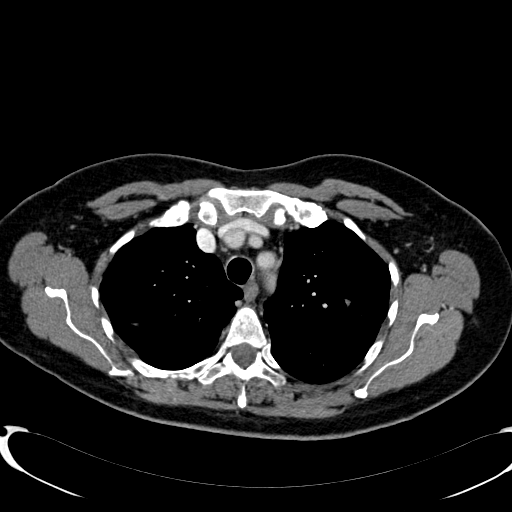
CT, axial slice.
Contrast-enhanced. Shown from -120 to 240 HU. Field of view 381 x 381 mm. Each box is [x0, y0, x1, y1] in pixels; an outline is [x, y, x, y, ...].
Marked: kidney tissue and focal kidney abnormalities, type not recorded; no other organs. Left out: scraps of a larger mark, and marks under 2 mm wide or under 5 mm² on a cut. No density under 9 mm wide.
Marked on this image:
No kidney is on this slice, which lies roughly 20 cm above the level of the kidneys.